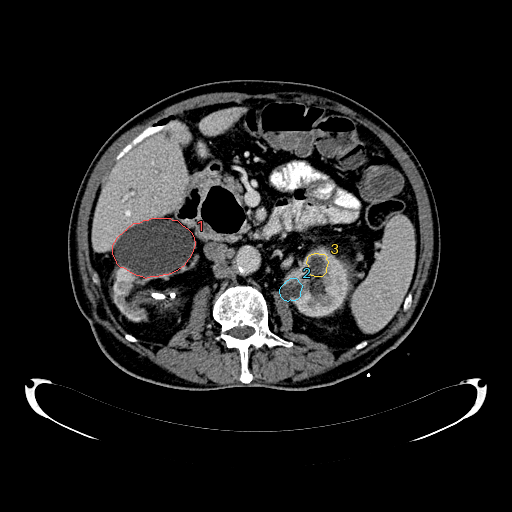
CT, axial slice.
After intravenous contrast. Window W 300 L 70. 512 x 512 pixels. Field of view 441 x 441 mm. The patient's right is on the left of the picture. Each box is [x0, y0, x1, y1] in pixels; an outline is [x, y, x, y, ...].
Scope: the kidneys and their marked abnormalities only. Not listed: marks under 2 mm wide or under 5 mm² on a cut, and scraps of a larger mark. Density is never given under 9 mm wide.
Right kidney tissue: outline [118, 265, 124, 266, 131, 271, 144, 277, 140, 277, 135, 280, 136, 286, 130, 293, 128, 297, 130, 302, 135, 307, 147, 313, 148, 319, 146, 321, 133, 323, 131, 322, 121, 315, 112, 300, 111, 285, 113, 283, 113, 271, 114, 269, 116, 271, 117, 270]. Left kidney tissue: outline [325, 247, 332, 252, 333, 256, 343, 265, 346, 271, 348, 278, 346, 296, 342, 303, 332, 312, 332, 315, 325, 315, 322, 317, 308, 317, 299, 313, 289, 299, 295, 299, 299, 296, 301, 286, 296, 280, 291, 280, 283, 286, 282, 284, 286, 274, 289, 271, 301, 267, 301, 264, 303, 264, 306, 255, 310, 251].
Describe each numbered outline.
1. The right kidney has a focal lesion of 69 mm, about 15 HU inside, near water density.
2. The left kidney has a focal lesion of 19 mm, medial part, average density 15 HU, lower than the kidney tissue beside it (about 90 HU).
3. 19 mm focal lesion of the left kidney, anterior part, attenuation near 15 HU, hypodense to the adjacent parenchyma (95 HU).